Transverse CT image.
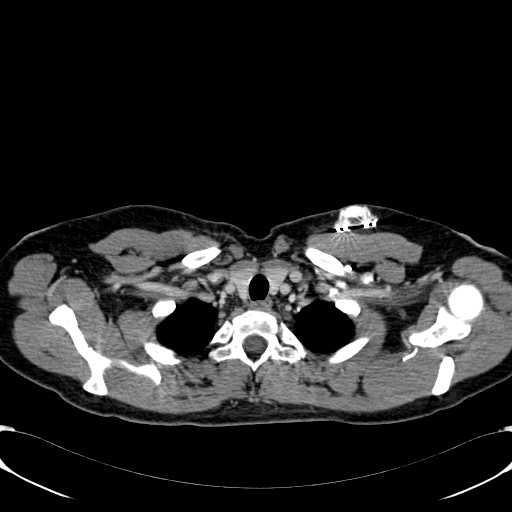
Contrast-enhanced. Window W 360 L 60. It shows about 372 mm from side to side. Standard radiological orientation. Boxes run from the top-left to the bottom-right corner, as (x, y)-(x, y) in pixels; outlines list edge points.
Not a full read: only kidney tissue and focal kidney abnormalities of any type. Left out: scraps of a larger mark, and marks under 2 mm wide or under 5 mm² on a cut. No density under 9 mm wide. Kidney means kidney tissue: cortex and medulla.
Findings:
No kidney is on this slice, which lies about 21 cm above the level of the kidneys.